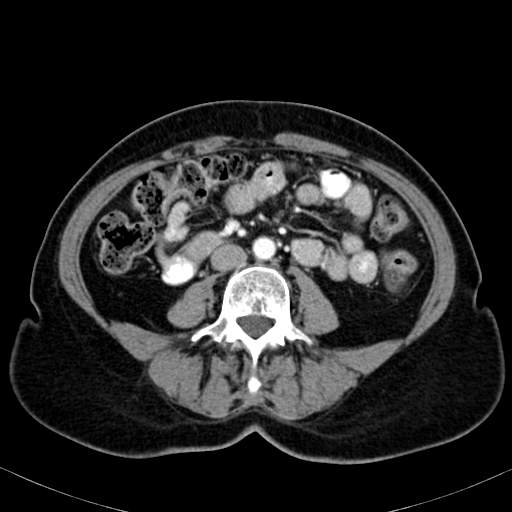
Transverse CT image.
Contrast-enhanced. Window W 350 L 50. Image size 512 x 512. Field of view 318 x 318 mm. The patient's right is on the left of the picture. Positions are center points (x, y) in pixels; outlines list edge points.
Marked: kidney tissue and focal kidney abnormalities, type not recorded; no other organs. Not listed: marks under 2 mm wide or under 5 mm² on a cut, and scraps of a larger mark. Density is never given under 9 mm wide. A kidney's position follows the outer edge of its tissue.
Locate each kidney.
This slice is less than 3 cm below the level of the kidneys and shows no kidney.
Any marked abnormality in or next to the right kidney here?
No.
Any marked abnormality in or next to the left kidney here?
No.